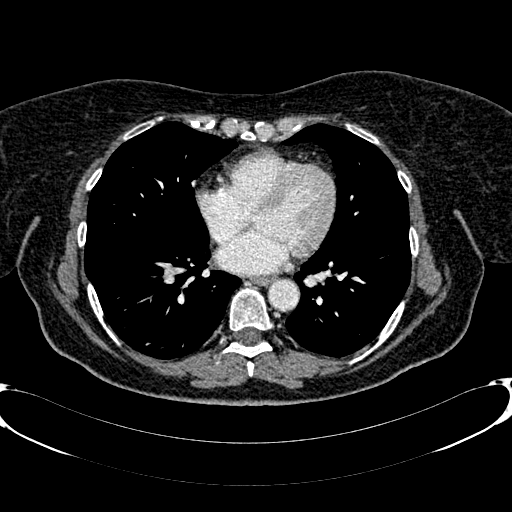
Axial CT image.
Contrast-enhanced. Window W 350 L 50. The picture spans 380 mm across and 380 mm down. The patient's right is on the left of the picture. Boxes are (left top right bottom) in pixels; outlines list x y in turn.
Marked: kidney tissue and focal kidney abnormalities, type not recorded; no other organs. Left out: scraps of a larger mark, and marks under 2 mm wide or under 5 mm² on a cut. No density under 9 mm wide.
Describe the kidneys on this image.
No kidney is on this slice, which lies about 11 cm above the level of the kidney.